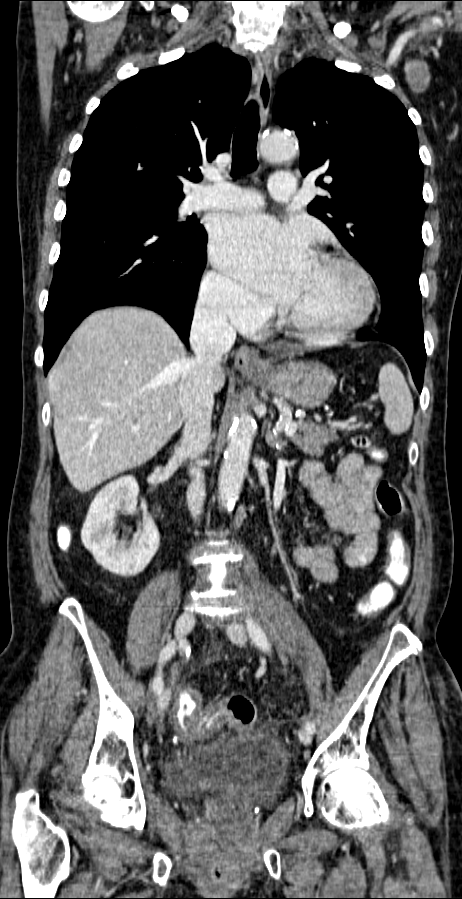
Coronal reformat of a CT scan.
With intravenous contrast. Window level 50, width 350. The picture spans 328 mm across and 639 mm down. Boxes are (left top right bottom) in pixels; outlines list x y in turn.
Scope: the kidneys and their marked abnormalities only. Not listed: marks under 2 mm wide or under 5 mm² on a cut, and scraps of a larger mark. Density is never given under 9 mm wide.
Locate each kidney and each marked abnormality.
Right kidney tissue: (79 475 162 578). No left kidney on this image.
The right kidney shows no marked focal lesion here.